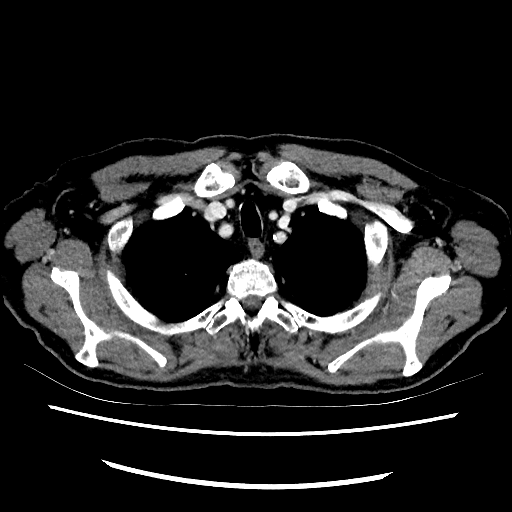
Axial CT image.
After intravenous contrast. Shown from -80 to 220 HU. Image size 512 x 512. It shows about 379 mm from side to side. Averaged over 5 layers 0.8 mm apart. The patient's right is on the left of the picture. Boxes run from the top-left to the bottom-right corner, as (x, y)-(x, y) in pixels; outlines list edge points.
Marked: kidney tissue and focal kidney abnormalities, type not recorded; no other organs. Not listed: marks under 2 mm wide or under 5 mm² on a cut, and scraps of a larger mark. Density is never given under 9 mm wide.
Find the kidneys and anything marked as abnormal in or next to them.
No kidney is on this slice, which lies about 26 cm above the level of the kidneys.